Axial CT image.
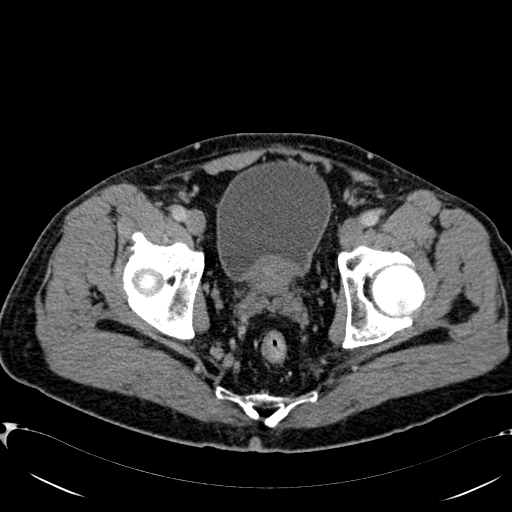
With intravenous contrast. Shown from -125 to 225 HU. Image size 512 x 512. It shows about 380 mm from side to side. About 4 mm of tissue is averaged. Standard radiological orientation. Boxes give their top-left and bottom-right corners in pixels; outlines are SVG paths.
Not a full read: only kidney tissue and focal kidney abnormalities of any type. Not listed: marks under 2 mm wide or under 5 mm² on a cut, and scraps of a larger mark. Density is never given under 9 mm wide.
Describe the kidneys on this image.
This slice is about 16 cm below the level of the kidney and shows no kidney.